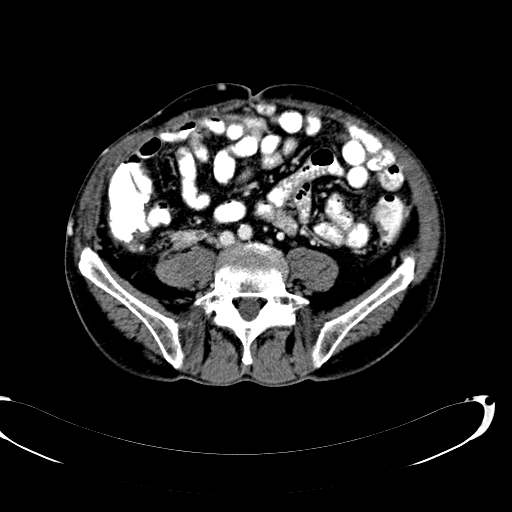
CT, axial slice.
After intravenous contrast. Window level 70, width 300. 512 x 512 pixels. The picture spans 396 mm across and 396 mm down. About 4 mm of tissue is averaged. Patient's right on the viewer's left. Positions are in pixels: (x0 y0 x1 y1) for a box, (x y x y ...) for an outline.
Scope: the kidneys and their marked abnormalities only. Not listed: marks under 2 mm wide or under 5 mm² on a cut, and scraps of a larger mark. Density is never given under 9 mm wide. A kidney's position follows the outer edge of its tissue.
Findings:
No kidney is on this slice, which lies about 3 cm below the level of the kidney.